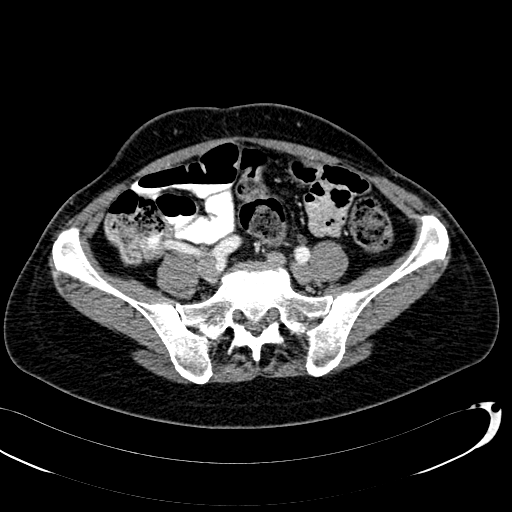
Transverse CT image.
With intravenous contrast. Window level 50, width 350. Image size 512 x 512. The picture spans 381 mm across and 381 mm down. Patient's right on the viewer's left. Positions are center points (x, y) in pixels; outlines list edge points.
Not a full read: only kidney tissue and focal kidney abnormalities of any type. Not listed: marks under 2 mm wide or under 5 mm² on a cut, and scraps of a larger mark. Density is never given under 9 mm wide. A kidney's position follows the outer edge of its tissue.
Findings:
The slice lies below the level of the kidneys, by about 6 cm; no kidney tissue is cut.